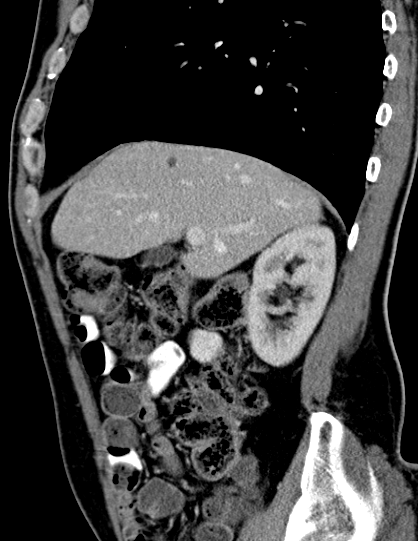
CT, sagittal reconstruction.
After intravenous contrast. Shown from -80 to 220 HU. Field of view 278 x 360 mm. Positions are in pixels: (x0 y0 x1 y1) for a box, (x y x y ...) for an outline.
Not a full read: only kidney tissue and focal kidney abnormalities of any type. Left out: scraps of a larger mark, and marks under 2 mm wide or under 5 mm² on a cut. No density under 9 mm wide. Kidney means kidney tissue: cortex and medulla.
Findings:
Right kidney tissue: outline (311 225 327 227 331 230 334 235 336 252 334 282 326 305 322 312 321 318 311 333 302 351 289 364 280 367 274 367 260 359 254 351 249 338 247 305 248 296 253 285 254 266 262 252 278 238 297 228).
No focal abnormality is marked in the right kidney on this image.